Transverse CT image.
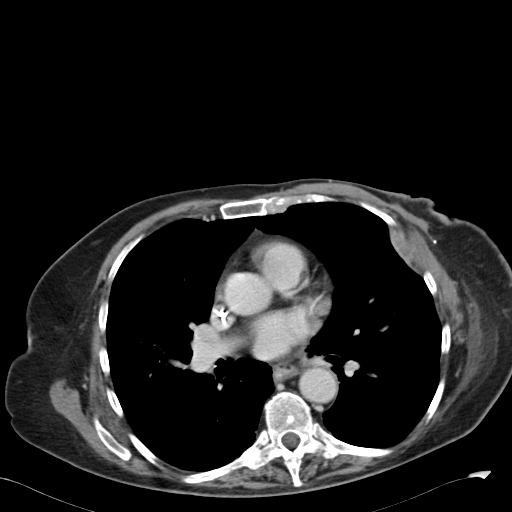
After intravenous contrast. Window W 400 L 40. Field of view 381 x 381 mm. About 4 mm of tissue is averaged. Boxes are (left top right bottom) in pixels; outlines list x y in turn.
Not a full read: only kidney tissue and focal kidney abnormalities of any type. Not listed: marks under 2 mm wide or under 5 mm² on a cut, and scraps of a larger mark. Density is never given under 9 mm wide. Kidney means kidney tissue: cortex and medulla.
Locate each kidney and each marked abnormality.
The slice lies above the level of the kidneys, by about 9 cm; no kidney tissue is cut.